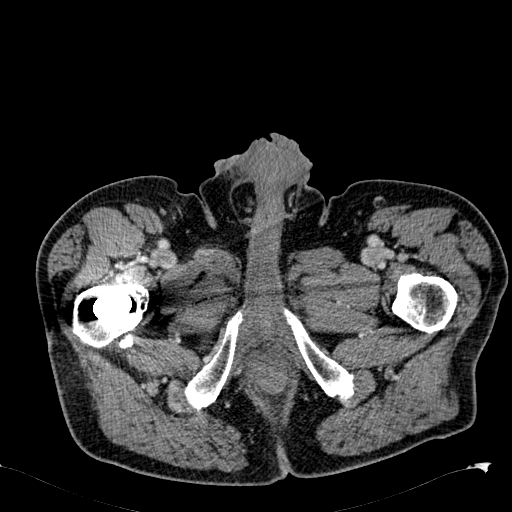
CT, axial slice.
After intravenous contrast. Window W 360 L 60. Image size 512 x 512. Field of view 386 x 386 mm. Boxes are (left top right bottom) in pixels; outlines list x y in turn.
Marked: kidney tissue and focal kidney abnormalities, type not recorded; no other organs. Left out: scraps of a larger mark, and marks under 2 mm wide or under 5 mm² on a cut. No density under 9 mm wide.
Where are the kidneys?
No kidney is on this slice, which lies about 20 cm below the level of the kidney.
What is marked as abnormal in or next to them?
None.